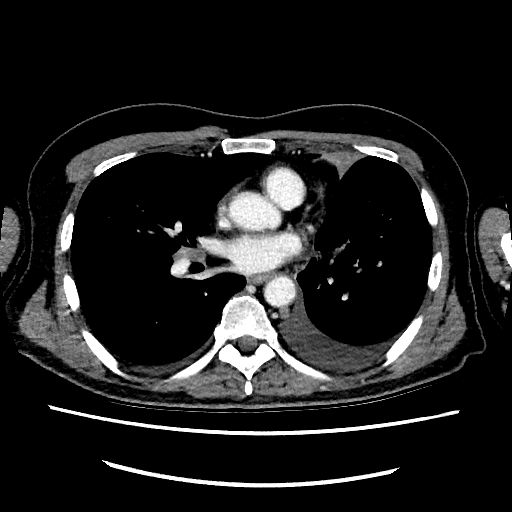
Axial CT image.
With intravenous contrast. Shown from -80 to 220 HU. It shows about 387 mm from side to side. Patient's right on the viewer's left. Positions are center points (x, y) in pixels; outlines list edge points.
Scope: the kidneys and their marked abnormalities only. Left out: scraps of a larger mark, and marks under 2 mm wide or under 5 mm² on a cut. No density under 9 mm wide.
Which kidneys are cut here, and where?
This slice is roughly 13 cm above the level of the kidney and shows no kidney.
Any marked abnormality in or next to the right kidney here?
No.
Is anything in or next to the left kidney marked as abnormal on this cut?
No.